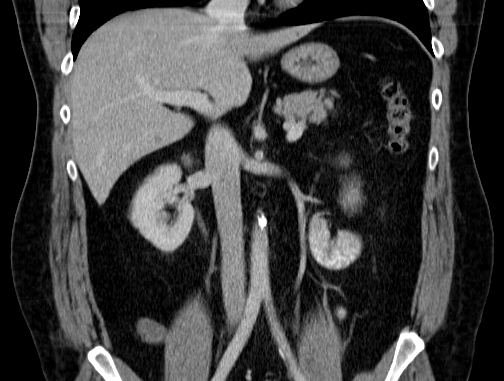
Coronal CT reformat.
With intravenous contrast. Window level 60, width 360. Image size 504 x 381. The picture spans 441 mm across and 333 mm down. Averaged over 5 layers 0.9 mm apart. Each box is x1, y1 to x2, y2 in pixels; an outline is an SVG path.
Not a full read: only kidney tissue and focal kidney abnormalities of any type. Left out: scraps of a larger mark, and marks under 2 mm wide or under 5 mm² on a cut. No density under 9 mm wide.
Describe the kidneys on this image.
Right kidney tissue: outline M168 165L176 166L180 171L178 181L173 187V192L178 201L191 204L194 209V220L190 233L181 245L174 252H162L142 235L134 225L132 218L133 203L135 195L138 190L155 171L161 167Z. Left kidney tissue: outline M350 187H358L360 189L361 197L358 206L354 209L348 210L346 208L345 194Z.
No lesion is recorded in either kidney on this cut.